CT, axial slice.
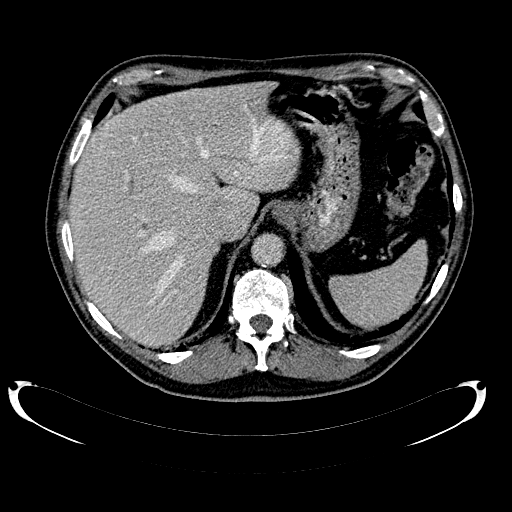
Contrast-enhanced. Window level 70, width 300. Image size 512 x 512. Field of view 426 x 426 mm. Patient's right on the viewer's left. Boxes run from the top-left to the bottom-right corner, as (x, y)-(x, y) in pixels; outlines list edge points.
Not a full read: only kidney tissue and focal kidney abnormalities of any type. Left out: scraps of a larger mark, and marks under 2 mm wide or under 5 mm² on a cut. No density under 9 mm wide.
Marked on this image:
The slice lies above the level of the kidneys, by less than 3 cm; no kidney tissue is cut.